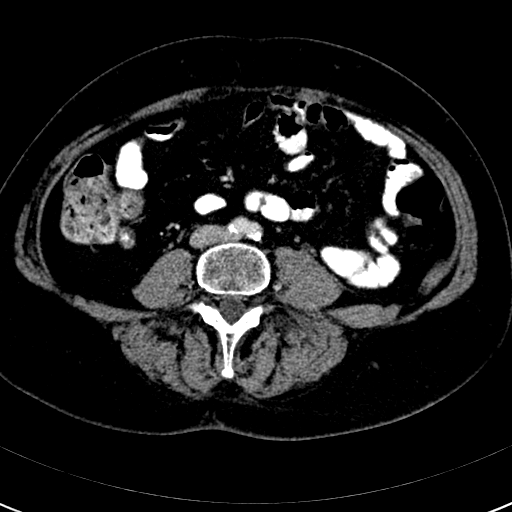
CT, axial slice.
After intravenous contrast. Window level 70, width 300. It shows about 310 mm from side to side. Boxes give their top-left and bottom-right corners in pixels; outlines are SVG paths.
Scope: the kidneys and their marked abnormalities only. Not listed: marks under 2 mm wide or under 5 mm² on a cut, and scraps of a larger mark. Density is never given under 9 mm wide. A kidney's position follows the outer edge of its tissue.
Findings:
No kidney is on this slice, which lies roughly 4 cm below the level of the kidneys.